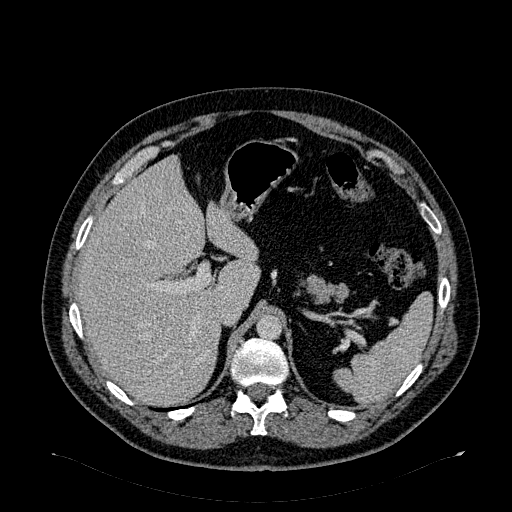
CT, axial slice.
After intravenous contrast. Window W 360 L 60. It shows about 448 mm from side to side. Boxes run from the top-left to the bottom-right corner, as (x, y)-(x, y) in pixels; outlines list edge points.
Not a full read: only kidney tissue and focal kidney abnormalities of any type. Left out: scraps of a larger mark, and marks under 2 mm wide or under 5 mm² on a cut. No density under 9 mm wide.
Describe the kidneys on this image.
This slice is less than 3 cm above the level of the kidneys and shows no kidney.